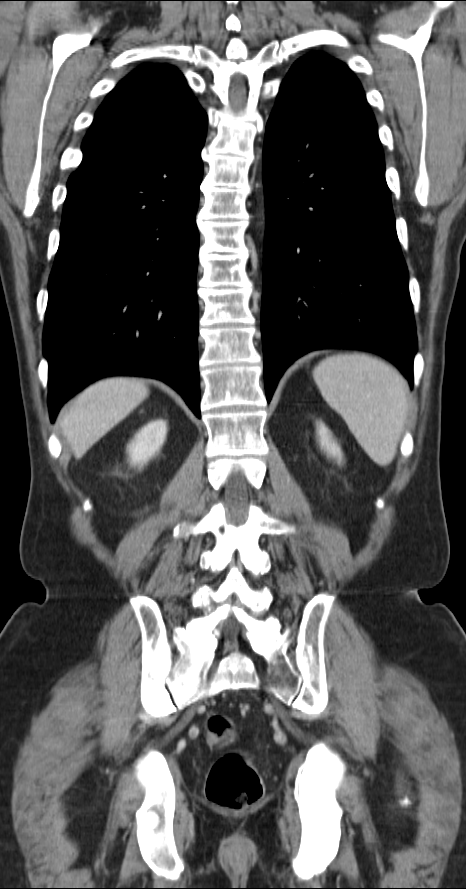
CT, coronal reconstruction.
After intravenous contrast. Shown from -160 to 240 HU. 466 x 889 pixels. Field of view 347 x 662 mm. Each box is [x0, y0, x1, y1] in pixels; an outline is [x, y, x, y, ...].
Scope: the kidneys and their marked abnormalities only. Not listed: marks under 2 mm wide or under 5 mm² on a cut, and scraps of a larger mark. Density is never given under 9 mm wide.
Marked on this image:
Right kidney tissue: outline [154, 421, 164, 421, 168, 426, 168, 433, 166, 435, 165, 443, 159, 451, 158, 455, 142, 468, 136, 468, 131, 463, 130, 460, 128, 450, 129, 443, 139, 430]. Left kidney tissue: outline [318, 422, 321, 422, 326, 426, 334, 439, 340, 446, 342, 452, 342, 461, 339, 463, 335, 459, 333, 459, 327, 455, 319, 447, 317, 437, 317, 424].
No focal abnormality is marked in either kidney on this image.